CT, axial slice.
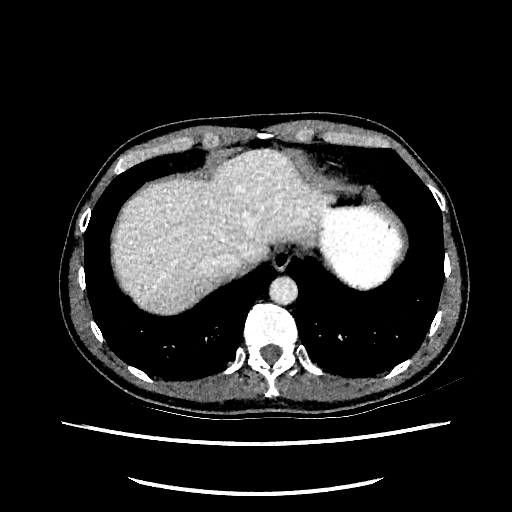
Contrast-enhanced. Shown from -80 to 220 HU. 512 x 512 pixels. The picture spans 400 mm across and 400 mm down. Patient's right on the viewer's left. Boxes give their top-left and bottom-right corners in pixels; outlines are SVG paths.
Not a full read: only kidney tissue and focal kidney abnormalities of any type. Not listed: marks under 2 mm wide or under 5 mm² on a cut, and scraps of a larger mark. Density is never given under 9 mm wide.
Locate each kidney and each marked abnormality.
No kidney is on this slice, which lies about 5 cm above the level of the kidneys.